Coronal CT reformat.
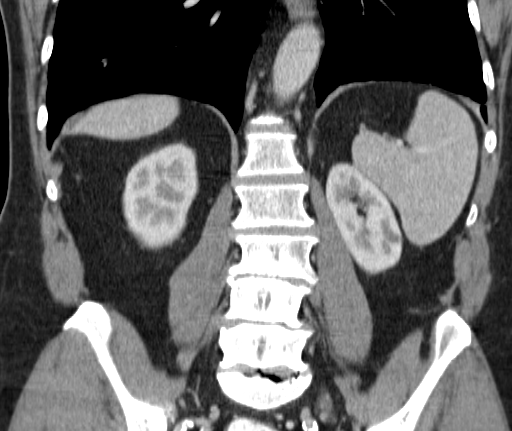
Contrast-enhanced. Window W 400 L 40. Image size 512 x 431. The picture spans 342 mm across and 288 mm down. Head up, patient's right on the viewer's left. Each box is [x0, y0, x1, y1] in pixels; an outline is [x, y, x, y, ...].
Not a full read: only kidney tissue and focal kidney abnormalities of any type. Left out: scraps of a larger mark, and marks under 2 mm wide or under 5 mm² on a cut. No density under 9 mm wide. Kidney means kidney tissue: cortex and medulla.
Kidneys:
The right renal parenchyma is at [122, 142, 200, 249]. Left kidney tissue: [324, 160, 404, 275].
[{"finding": "focal abnormality", "kidney": "left", "site": "lateral part", "size": "7 x 6 mm", "location": "[390, 233, 401, 243]"}]
No focal abnormality is marked in the right kidney on this image.